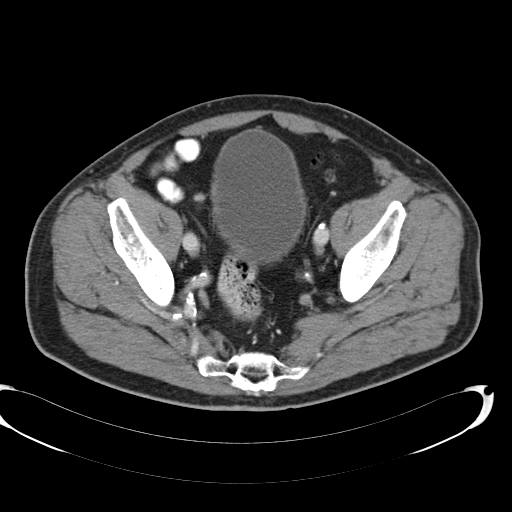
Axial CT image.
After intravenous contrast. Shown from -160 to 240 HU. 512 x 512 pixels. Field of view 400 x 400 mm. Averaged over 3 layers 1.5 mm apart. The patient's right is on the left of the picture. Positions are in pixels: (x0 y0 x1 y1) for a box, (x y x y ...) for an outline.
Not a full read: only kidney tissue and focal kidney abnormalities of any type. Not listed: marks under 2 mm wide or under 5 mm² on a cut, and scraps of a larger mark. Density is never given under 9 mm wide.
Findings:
No kidney is on this slice, which lies about 12 cm below the level of the kidney.